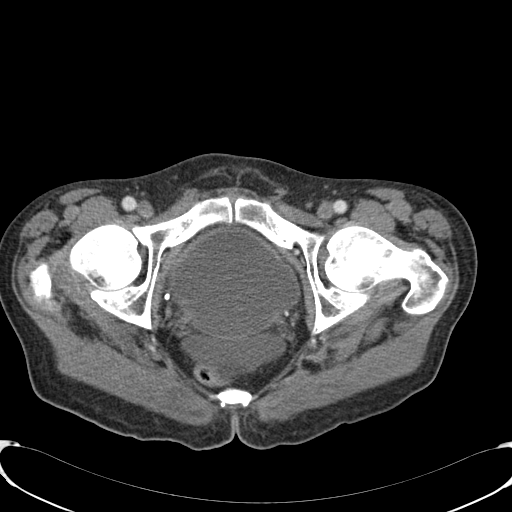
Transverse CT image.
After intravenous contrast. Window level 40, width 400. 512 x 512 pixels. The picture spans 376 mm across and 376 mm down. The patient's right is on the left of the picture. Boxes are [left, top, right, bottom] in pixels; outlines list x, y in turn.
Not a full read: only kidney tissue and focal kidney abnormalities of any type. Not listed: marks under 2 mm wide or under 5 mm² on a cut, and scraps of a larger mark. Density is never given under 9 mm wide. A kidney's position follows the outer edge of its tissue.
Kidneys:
This slice is roughly 16 cm below the level of the kidneys and shows no kidney.